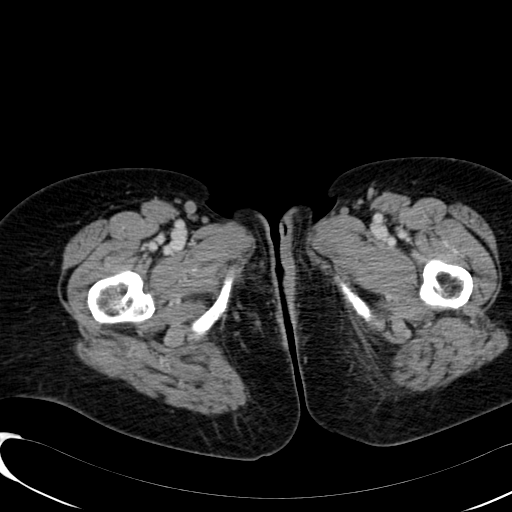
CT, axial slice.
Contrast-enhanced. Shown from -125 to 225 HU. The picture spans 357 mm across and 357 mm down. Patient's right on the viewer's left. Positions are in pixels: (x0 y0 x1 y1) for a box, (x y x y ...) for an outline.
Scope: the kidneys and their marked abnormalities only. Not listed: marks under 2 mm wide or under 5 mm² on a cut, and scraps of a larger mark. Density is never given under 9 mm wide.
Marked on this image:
The slice lies below the level of the kidneys, by about 23 cm; no kidney tissue is cut.